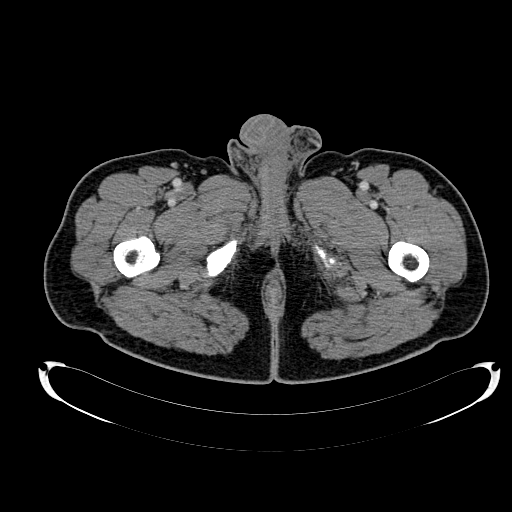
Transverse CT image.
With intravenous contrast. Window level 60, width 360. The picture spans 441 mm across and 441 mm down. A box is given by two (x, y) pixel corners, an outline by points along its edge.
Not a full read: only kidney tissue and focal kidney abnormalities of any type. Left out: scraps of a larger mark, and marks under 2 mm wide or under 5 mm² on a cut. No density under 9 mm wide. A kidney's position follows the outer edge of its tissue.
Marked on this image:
No kidney is on this slice, which lies roughly 24 cm below the level of the kidneys.